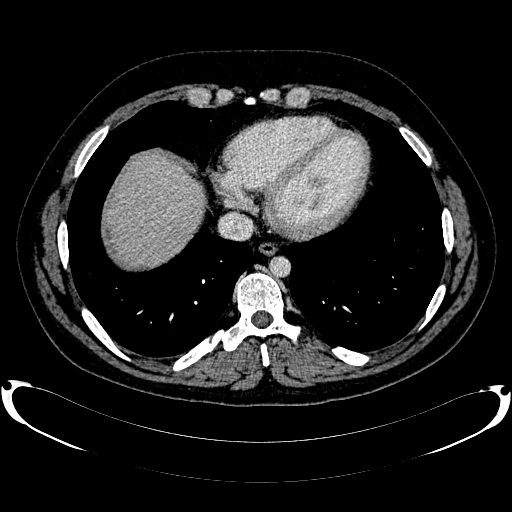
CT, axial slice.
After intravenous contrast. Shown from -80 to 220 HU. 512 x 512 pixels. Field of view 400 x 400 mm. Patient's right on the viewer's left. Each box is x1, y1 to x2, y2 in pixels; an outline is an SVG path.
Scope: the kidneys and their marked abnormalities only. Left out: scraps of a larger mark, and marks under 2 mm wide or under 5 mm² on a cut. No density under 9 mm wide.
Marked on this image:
The slice lies above the level of the kidneys, by roughly 9 cm; no kidney tissue is cut.